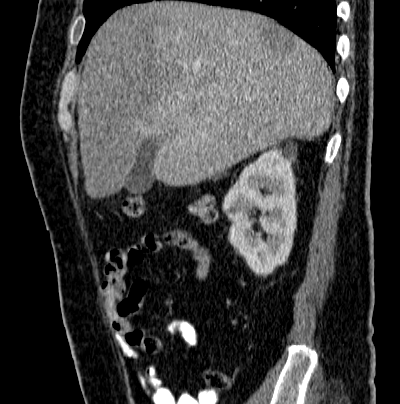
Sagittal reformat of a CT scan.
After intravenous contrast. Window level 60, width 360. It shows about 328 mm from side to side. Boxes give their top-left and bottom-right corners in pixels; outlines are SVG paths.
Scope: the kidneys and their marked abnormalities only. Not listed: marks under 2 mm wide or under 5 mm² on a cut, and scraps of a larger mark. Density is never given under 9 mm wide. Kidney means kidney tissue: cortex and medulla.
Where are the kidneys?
Right kidney tissue: outline M275 148L282 149V156L291 163L292 171L295 176L297 223L295 234L292 239L290 254L285 263L276 267L273 270V272L267 276H257L248 265L246 259L239 254L230 243V229L232 224L225 214L224 201L226 196L235 183L239 180V177L247 166L251 165L265 152H268Z.
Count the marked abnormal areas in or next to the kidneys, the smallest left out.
Two.
- The right kidney has an abnormality of 0.6 x 0.4 cm, anterior middle third, at x1=227 y1=207 x2=237 y2=213.
- Abnormality of the right kidney, posterior upper third, 1.7 x 1.4 cm, at x1=280 y1=142 x2=299 y2=164; mean about 15 HU, hypodense to the adjacent parenchyma (130 HU).